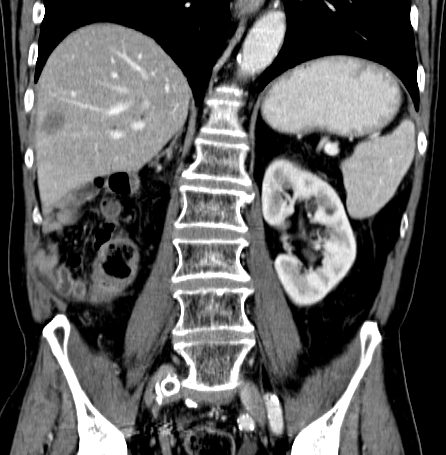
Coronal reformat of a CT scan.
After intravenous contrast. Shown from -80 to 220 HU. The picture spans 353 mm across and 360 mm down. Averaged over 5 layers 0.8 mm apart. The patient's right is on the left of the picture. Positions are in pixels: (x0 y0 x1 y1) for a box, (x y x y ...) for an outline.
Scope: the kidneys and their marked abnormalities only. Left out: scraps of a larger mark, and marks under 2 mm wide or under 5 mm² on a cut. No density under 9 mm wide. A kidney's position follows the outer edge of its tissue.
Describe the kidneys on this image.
There is no right kidney. Left kidney tissue: (260 157 358 308).
The left kidney has a lesion of 8 x 7 mm, lateral mid portion, at (324 206 336 217).